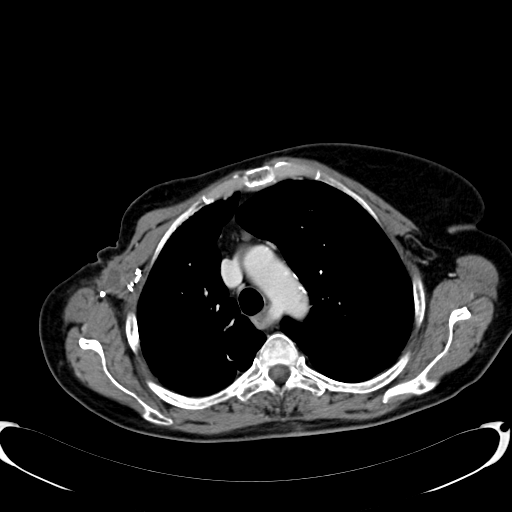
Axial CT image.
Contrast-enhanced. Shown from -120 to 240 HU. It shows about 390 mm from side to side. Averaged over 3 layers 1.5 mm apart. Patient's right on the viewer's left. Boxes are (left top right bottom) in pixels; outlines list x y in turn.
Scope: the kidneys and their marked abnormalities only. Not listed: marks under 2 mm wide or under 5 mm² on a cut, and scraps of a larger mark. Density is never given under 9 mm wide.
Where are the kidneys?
No kidney is on this slice, which lies about 21 cm above the level of the kidney.
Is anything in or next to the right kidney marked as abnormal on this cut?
No.
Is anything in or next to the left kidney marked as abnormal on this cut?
No.